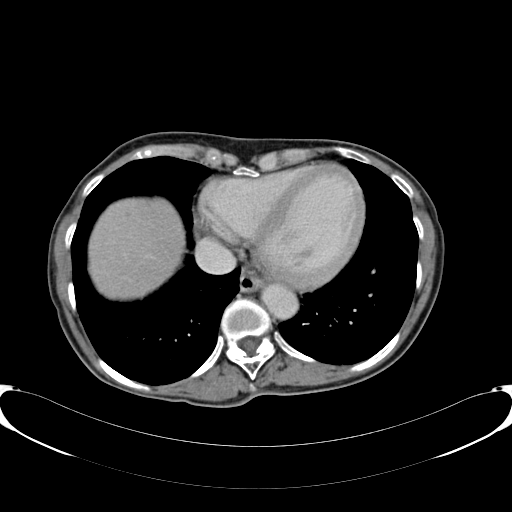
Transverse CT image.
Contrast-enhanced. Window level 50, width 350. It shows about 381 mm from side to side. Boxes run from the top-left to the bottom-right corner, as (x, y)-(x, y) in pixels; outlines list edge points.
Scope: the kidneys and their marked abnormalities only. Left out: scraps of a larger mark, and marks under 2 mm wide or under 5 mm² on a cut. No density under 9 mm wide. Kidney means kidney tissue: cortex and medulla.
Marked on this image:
The slice lies above the level of the kidneys, by about 5 cm; no kidney tissue is cut.